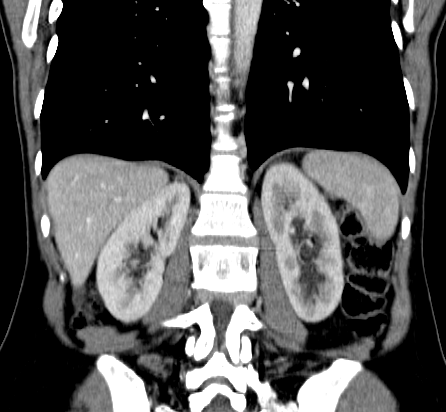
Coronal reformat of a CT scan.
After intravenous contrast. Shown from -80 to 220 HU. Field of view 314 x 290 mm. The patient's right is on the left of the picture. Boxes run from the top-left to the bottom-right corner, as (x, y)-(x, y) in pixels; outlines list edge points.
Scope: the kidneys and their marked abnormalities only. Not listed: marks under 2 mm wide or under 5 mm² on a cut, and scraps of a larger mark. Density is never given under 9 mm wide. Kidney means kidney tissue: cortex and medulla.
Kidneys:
Right kidney tissue: outline (173, 182) (182, 182) (188, 186) (190, 192) (189, 210) (185, 218) (185, 228) (179, 238) (178, 243) (172, 253) (165, 258) (162, 276) (163, 283) (160, 288) (158, 297) (147, 316) (144, 316) (135, 322) (125, 322) (119, 320) (115, 318) (106, 307) (105, 302) (98, 289) (96, 276) (99, 252) (115, 229) (132, 211) (134, 211) (147, 199) (157, 194). Left kidney tissue: outline (277, 164) (292, 165) (304, 173) (307, 178) (319, 190) (328, 203) (338, 225) (341, 250) (343, 254) (345, 283) (339, 305) (332, 314) (321, 322) (304, 322) (298, 317) (296, 311) (291, 305) (291, 302) (287, 296) (284, 279) (281, 277) (276, 248) (270, 237) (265, 216) (263, 213) (261, 202) (263, 182) (266, 173) (269, 169).
No focal abnormality is marked in either kidney on this image.